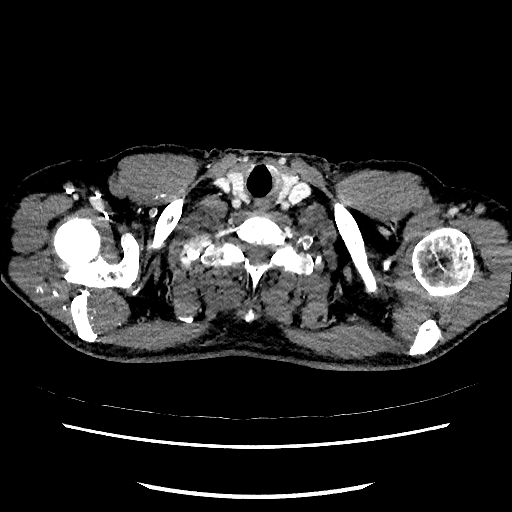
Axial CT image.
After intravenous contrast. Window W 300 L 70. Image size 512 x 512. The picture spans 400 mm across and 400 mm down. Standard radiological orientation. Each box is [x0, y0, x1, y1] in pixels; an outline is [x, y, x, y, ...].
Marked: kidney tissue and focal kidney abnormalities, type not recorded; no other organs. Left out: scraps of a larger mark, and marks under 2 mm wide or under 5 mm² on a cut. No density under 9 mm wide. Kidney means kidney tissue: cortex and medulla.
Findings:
The slice lies above the level of the kidneys, by roughly 26 cm; no kidney tissue is cut.